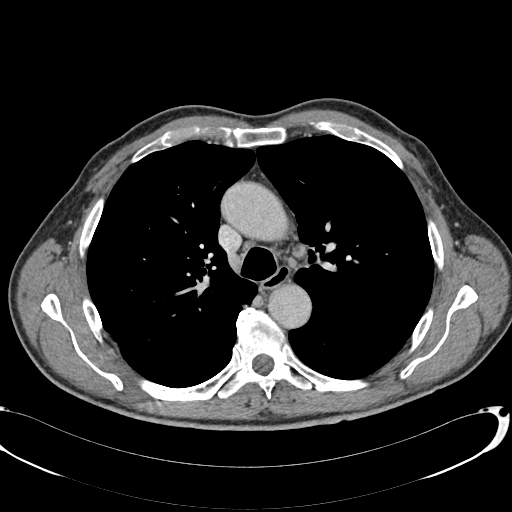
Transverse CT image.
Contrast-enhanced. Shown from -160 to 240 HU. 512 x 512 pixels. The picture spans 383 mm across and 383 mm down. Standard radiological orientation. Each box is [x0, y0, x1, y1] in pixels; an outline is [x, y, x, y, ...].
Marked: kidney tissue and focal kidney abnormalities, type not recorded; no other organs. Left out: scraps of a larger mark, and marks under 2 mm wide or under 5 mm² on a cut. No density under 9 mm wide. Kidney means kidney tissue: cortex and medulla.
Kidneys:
No kidney is on this slice, which lies roughly 20 cm above the level of the kidneys.